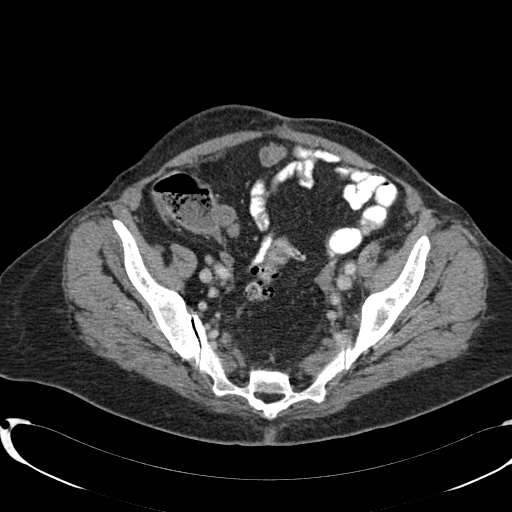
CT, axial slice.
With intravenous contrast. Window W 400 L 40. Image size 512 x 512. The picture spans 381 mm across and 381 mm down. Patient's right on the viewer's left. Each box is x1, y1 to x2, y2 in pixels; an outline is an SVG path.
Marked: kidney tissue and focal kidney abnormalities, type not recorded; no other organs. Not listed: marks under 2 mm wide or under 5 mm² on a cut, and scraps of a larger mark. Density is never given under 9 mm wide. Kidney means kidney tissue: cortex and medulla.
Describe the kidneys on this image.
No kidney is on this slice, which lies roughly 9 cm below the level of the kidneys.